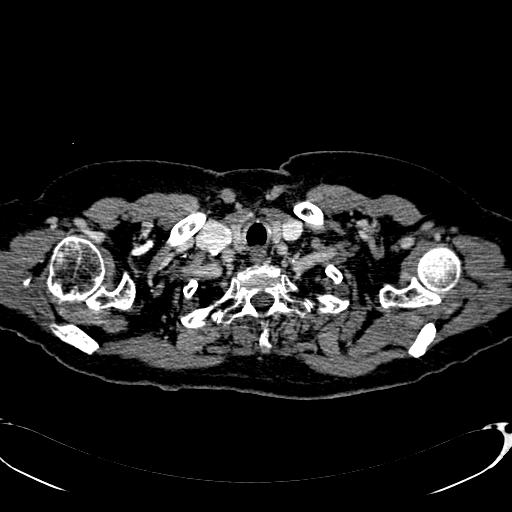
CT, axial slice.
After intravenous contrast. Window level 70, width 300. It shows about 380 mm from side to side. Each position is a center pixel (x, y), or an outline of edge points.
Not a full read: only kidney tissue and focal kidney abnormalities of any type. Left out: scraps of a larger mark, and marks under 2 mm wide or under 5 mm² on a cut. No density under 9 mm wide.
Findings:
The slice lies above the level of the kidneys, by roughly 26 cm; no kidney tissue is cut.